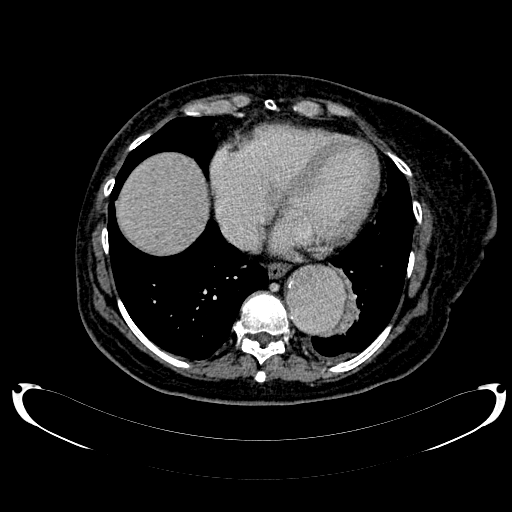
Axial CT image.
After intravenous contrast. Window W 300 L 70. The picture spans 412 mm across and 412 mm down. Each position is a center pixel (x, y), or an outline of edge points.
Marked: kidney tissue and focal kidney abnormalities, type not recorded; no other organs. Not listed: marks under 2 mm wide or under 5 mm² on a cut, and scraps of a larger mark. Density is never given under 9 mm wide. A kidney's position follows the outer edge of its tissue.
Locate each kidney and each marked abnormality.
This slice is about 8 cm above the level of the kidneys and shows no kidney.